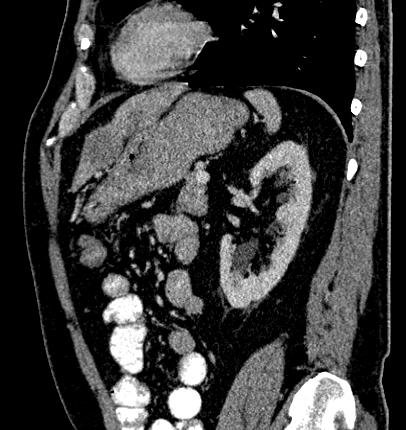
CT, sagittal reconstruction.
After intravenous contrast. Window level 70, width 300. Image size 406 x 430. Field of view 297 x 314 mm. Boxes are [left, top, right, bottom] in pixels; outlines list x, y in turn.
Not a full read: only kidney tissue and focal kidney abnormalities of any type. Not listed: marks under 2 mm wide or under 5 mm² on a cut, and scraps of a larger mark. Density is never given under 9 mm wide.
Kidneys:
Left kidney tissue: outline [286, 141, 293, 141, 299, 144, 308, 152, 309, 164, 311, 166, 312, 171, 312, 198, 307, 224, 301, 234, 300, 242, 298, 244, 294, 258, 287, 267, 285, 274, 282, 276, 281, 280, 275, 286, 274, 289, 263, 300, 253, 301, 251, 304, 243, 309, 235, 309, 230, 305, 226, 299, 220, 286, 220, 242, 226, 234, 233, 237, 232, 243, 234, 246, 234, 265, 237, 269, 240, 269, 242, 271, 242, 275, 245, 278, 247, 278, 249, 275, 258, 275, 260, 271, 267, 266, 270, 261, 271, 252, 277, 244, 278, 239, 282, 236, 282, 227, 278, 220, 278, 210, 289, 199, 290, 194, 293, 191, 294, 185, 296, 183, 292, 179, 287, 178, 287, 172, 278, 172, 267, 178, 258, 188, 254, 188, 251, 184, 251, 171, 261, 159, 276, 148, 279, 144, 284, 143].
Marked area at the sinus of the left kidney, at [233, 244, 252, 263]; lesion or part of the collecting system, not told apart; attenuation near 10 HU, close to water in density.